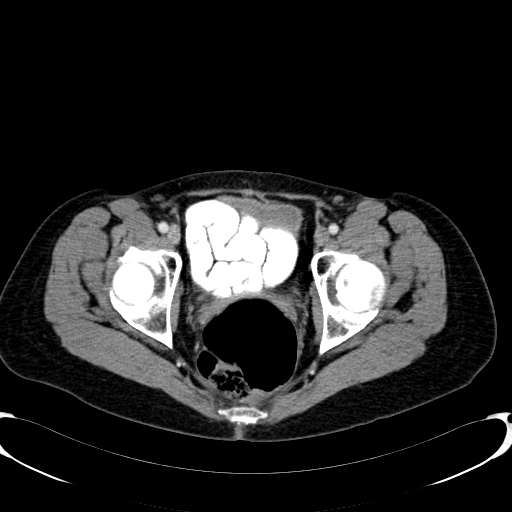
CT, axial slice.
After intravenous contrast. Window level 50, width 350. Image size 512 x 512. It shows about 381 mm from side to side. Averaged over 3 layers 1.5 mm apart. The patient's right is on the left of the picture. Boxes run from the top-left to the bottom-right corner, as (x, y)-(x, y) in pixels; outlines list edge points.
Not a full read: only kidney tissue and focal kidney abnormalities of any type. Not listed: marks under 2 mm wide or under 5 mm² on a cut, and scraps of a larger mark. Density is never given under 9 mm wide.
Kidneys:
The slice lies below the level of the kidneys, by roughly 17 cm; no kidney tissue is cut.